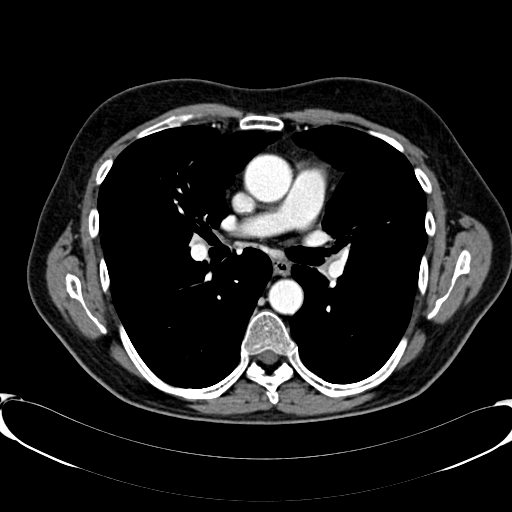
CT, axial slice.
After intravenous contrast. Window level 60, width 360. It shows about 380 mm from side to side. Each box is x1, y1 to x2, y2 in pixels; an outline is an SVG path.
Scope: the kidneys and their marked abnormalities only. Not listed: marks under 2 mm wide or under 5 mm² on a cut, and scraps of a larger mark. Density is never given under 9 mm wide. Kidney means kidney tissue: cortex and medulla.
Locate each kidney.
No kidney is on this slice, which lies roughly 18 cm above the level of the kidneys.
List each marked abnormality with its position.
None.